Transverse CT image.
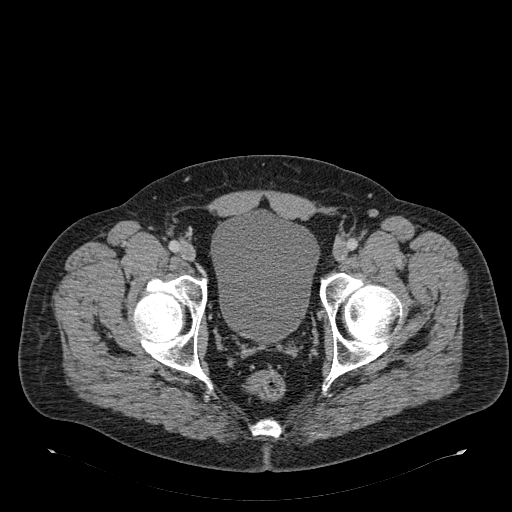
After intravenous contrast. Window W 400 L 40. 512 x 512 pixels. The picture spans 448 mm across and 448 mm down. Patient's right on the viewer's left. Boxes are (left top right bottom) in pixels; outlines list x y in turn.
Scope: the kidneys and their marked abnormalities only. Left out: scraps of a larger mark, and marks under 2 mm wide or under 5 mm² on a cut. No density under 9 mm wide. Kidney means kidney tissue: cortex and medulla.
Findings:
No kidney is on this slice, which lies roughly 20 cm below the level of the kidneys.